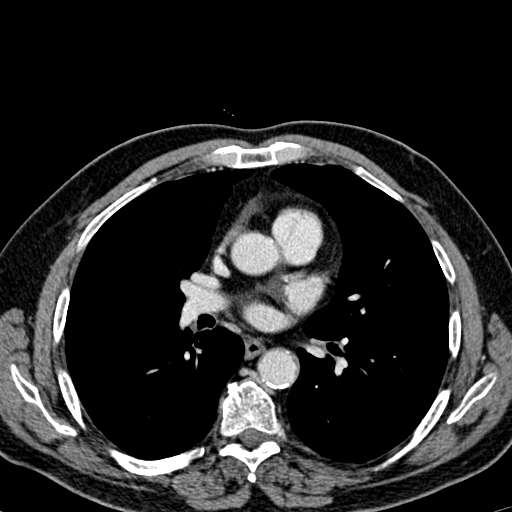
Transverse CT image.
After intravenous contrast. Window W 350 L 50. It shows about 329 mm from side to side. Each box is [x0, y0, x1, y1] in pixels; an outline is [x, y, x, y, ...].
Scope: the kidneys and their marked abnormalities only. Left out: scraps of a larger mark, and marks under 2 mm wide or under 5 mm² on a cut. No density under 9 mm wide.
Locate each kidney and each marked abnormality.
This slice is about 11 cm above the level of the kidneys and shows no kidney.